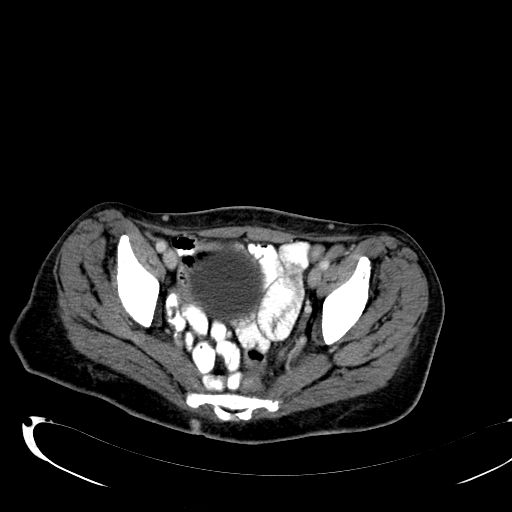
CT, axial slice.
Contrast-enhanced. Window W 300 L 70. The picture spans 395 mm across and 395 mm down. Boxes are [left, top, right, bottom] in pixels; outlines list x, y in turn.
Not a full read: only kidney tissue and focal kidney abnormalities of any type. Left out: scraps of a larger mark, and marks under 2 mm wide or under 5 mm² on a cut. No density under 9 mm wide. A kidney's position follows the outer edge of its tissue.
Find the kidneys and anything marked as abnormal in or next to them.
No kidney is on this slice, which lies roughly 10 cm below the level of the kidneys.